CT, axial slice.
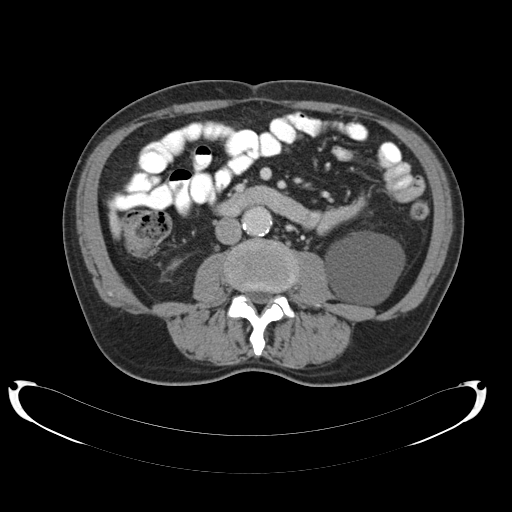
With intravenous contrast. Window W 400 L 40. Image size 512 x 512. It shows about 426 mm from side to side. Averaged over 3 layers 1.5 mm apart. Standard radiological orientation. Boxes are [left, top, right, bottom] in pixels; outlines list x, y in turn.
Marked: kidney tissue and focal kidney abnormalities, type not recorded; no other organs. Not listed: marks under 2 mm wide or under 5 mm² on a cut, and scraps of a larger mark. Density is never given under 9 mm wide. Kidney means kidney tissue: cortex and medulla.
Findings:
The right kidney is barely touched by this cut. On the left, this cut meets only the focal lesion; it joins the kidney tissue on other slices.
[{"finding": "focal lesion", "kidney": "left", "size": "6.9 x 6.3 cm", "density": "attenuation near 5 HU, near water density", "location": "outline [357, 231, 372, 231, 392, 237, 397, 240, 402, 246, 406, 256, 404, 269, 392, 293, 385, 300, 373, 306, 358, 306, 348, 304, 340, 298, 338, 298, 332, 290, 324, 270, 324, 258, 327, 253, 327, 250, 331, 245, 337, 239, 349, 236, 353, 232]"}]